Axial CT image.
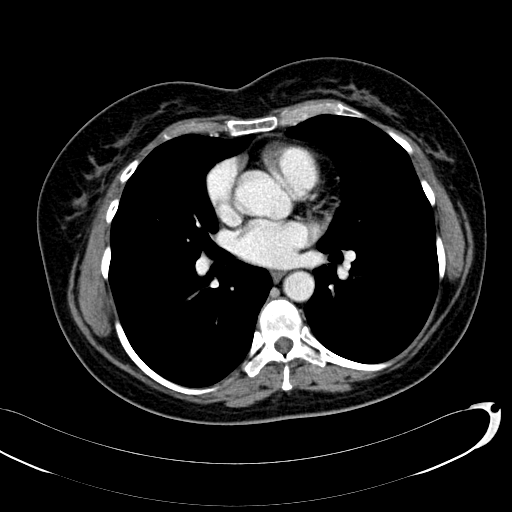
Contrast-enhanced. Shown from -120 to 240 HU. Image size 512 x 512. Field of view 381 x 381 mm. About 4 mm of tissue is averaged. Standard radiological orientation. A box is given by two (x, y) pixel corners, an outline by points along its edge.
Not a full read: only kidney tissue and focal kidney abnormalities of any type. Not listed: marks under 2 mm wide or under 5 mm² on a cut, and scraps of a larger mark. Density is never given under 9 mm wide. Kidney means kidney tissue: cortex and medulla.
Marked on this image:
The slice lies above the level of the kidneys, by roughly 13 cm; no kidney tissue is cut.